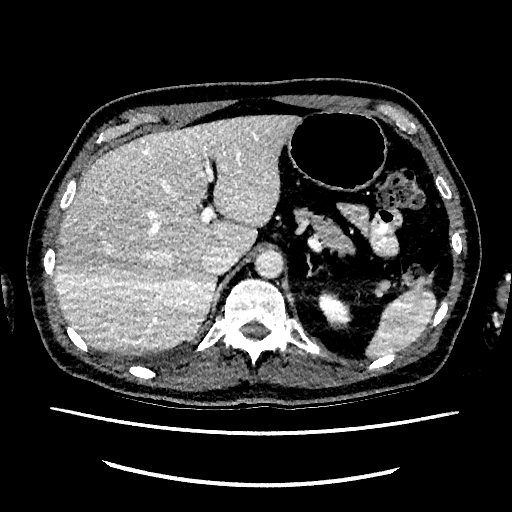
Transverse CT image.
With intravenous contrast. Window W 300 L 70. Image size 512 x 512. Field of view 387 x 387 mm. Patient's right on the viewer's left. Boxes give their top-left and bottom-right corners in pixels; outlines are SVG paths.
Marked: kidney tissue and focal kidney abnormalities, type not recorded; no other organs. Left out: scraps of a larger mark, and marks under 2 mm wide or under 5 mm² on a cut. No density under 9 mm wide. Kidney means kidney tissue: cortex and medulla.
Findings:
No right kidney on this image. Left kidney tissue: outline M320 296H327L328 298L336 299L338 302L343 303L345 306H347L349 310V313L351 314V320L348 322L347 325H335L329 323L327 317L321 311L319 306Z; the slice crosses its upper third.
No focal abnormality is marked in the left kidney on this image.